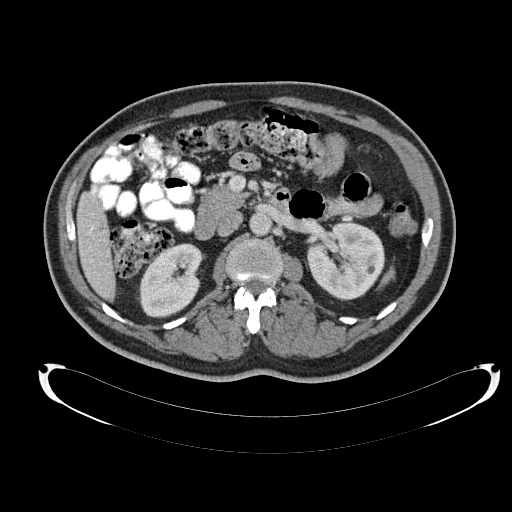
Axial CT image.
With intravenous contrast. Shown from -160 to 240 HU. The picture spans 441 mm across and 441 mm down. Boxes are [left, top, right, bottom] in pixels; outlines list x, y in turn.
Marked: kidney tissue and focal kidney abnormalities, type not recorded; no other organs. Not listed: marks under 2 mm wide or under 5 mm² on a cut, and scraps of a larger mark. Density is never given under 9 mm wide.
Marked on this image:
Right kidney tissue: outline [182, 244, 189, 244, 195, 247, 200, 252, 201, 262, 195, 270, 199, 281, 198, 290, 193, 299, 180, 311, 165, 317, 149, 316, 145, 312, 141, 301, 141, 283, 143, 277, 152, 262, 160, 254, 172, 247]. Left kidney tissue: outline [350, 223, 365, 226, 366, 228, 375, 232, 375, 234, 380, 238, 384, 251, 384, 265, 381, 273, 378, 275, 375, 282, 365, 294, 353, 298, 352, 300, 341, 300, 340, 298, 331, 295, 328, 291, 320, 287, 313, 279, 308, 262, 308, 248, 312, 245, 323, 249, 333, 263, 339, 268, 342, 265, 346, 267, 351, 266, 353, 265, 351, 264, 352, 260, 349, 257, 348, 249, 339, 246, 338, 241, 334, 238, 332, 233, 333, 226, 337, 224], cut through its middle third.
- 8 x 6 mm lesion of the left kidney, lateral part, at [366, 265, 377, 275].
The right kidney shows no marked lesion here.